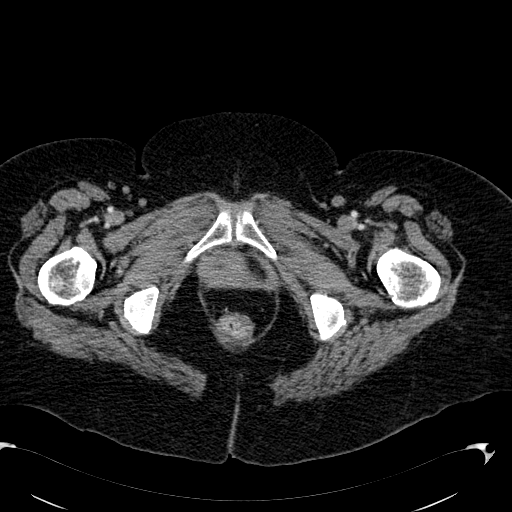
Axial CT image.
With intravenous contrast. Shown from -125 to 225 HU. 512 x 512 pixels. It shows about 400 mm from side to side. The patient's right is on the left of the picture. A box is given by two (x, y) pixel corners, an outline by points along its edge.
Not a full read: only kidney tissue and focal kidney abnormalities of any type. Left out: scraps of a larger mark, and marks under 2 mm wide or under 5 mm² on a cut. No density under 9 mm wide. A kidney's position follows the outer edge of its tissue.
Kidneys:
This slice is roughly 22 cm below the level of the kidneys and shows no kidney.